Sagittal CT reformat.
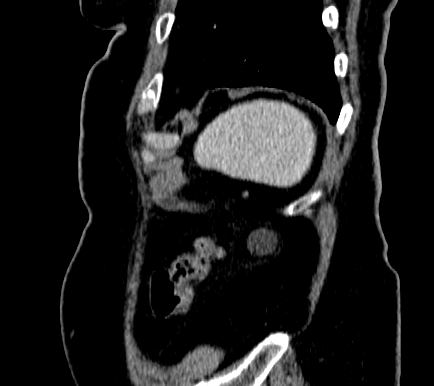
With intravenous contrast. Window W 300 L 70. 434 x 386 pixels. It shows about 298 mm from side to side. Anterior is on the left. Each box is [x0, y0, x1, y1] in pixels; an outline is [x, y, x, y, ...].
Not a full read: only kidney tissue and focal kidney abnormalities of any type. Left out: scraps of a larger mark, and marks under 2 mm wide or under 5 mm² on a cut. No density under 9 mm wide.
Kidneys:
No left kidney tissue is outlined on this cut, only the focal lesion.
[{"finding": "focal lesion", "kidney": "left", "size": "2.2 x 1.9 cm", "density": "mean about 5 HU, close to water in density", "location": "[247, 226, 279, 256]"}]